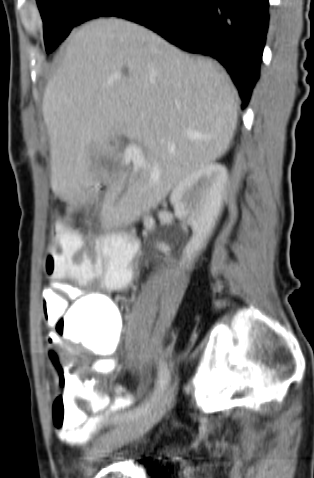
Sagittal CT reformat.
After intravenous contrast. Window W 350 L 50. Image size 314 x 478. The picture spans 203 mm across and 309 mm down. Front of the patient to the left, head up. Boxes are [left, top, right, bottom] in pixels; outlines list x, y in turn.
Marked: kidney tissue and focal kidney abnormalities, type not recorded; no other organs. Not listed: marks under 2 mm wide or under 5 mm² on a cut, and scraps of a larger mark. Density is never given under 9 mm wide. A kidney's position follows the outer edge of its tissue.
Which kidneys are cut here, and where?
The right renal parenchyma is at [168, 160, 232, 264].
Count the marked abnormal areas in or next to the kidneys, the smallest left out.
None.
No focal abnormality is marked in the right kidney on this image.